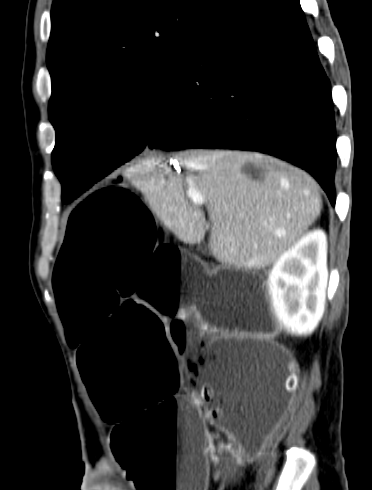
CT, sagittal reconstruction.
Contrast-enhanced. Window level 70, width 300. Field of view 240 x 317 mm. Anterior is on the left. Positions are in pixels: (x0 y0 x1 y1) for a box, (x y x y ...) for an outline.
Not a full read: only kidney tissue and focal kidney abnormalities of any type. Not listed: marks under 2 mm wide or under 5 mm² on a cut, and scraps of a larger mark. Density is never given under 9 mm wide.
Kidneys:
Right kidney tissue: outline (313 230 321 230 324 233 327 241 326 296 325 305 320 321 313 331 302 334 295 331 289 331 280 320 271 295 269 276 284 253 303 235).
The right kidney shows no marked focal lesion here.